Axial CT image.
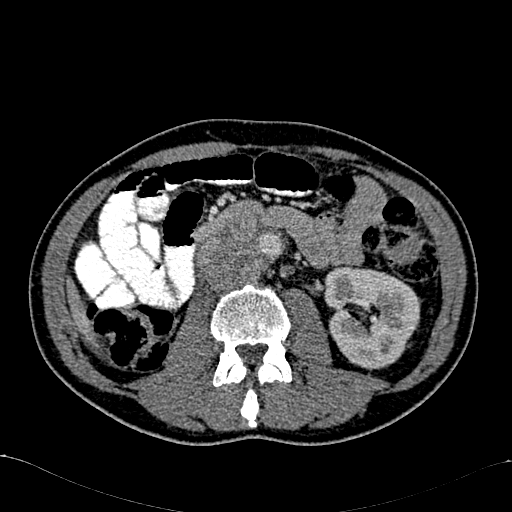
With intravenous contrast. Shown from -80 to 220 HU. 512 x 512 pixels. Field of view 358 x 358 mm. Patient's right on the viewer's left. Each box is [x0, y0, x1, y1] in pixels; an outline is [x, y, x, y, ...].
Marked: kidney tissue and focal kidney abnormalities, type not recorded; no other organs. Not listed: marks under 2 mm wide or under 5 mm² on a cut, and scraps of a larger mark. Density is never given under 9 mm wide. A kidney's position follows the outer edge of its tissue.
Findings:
The right renal fossa holds no kidney. Left kidney tissue: [323, 265, 422, 371].
The left kidney shows no marked focal abnormality here.